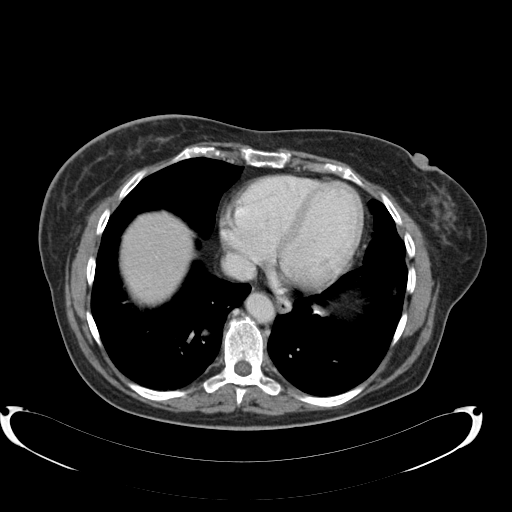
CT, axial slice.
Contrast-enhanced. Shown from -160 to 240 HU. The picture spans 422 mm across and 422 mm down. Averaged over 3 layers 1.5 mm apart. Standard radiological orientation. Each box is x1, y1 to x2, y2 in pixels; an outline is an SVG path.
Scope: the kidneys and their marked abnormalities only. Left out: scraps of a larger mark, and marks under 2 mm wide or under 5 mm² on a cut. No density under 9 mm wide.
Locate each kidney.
This slice is about 6 cm above the level of the kidneys and shows no kidney.
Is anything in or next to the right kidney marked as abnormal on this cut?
No.
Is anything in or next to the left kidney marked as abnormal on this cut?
No.